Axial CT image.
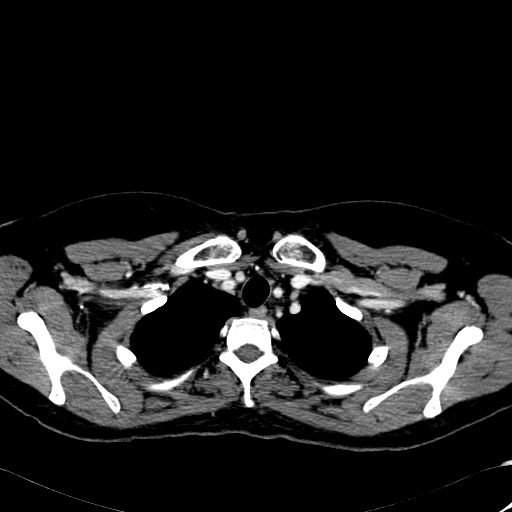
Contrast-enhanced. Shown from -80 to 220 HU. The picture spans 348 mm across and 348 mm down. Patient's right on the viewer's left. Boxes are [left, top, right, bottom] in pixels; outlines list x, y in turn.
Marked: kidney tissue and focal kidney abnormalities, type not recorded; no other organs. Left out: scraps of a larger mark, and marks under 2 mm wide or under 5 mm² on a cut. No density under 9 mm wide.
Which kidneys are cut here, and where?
No kidney is on this slice, which lies about 23 cm above the level of the kidneys.
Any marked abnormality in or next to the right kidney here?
No.
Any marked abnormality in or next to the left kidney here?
No.